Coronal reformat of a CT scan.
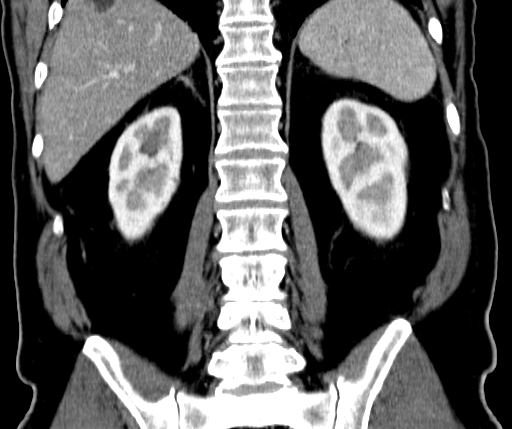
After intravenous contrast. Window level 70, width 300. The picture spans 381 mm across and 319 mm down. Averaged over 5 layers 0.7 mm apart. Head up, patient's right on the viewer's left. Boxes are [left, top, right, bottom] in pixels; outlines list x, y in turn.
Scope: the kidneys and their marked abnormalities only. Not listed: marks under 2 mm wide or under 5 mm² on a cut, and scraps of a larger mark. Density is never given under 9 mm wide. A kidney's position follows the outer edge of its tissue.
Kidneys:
Right kidney tissue: outline [166, 105, 174, 107, 180, 115, 182, 158, 180, 164, 179, 177, 174, 178, 174, 180, 177, 183, 177, 186, 163, 212, 157, 216, 145, 233, 140, 238, 133, 240, 128, 239, 125, 237, 118, 226, 112, 204, 108, 196, 111, 157, 117, 146, 118, 140, 121, 138, 126, 129, 132, 123, 134, 123, 142, 115, 159, 109]. Left kidney tissue: outline [337, 99, 355, 99, 359, 103, 364, 103, 366, 105, 378, 107, 382, 111, 384, 111, 394, 121, 406, 145, 408, 153, 407, 166, 405, 169, 406, 212, 400, 230, 392, 238, 374, 238, 357, 226, 355, 226, 349, 218, 348, 213, 345, 210, 344, 205, 331, 182, 324, 159, 322, 133, 325, 115, 329, 108].
Lesion of the right kidney, medial mid portion, 5 by 4 mm, at [172, 176, 181, 184].